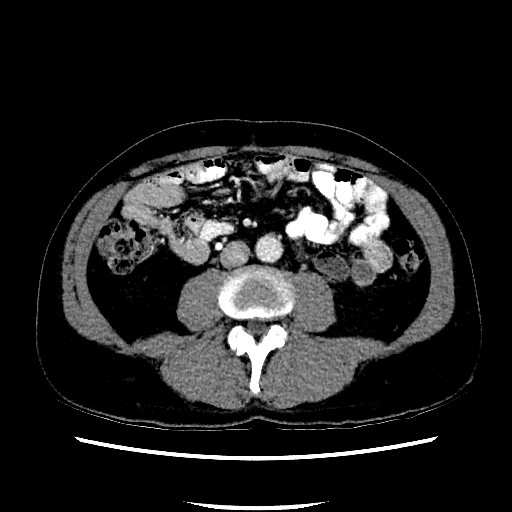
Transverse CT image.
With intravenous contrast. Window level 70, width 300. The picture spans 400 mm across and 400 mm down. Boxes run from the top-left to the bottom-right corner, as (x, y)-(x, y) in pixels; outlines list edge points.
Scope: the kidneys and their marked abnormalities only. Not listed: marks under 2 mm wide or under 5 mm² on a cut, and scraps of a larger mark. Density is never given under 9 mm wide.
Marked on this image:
This slice is less than 3 cm below the level of the kidneys and shows no kidney.